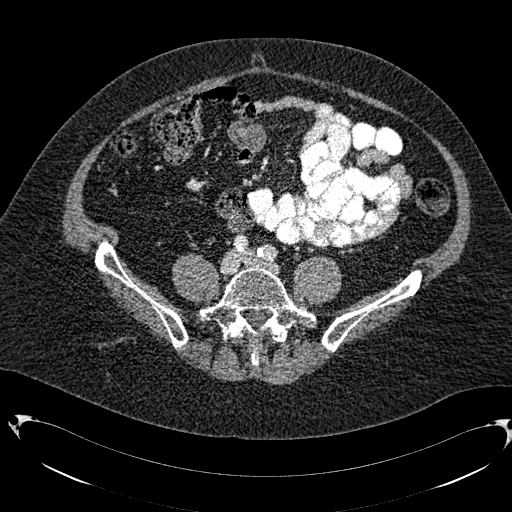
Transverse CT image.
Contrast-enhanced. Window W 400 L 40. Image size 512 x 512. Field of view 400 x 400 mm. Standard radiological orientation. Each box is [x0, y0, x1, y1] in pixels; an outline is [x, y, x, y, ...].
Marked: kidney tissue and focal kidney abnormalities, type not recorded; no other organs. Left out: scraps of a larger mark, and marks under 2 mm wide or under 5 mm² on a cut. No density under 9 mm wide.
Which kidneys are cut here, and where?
No kidney is on this slice, which lies less than 3 cm below the level of the kidneys.
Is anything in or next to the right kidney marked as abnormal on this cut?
No.
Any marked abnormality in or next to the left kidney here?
No.